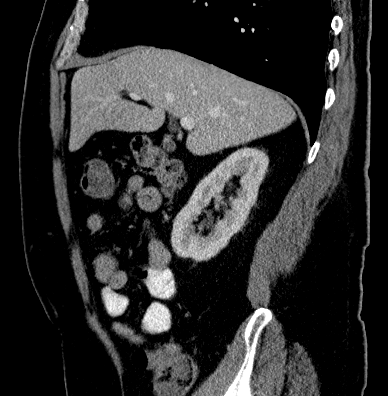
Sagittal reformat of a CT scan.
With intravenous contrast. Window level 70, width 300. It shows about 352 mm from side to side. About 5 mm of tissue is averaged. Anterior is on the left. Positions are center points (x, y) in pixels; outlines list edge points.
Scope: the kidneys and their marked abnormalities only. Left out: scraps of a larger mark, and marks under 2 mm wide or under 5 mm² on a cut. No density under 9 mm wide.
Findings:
Right kidney tissue: outline (241, 148) (258, 149) (266, 153) (269, 159) (266, 177) (258, 190) (258, 200) (250, 212) (249, 219) (229, 241) (226, 248) (211, 259) (195, 260) (187, 257) (180, 257) (172, 248) (172, 242) (170, 238) (170, 234) (174, 227) (175, 219) (190, 198) (196, 186) (202, 179) (230, 154).
The right kidney shows no marked abnormality here.